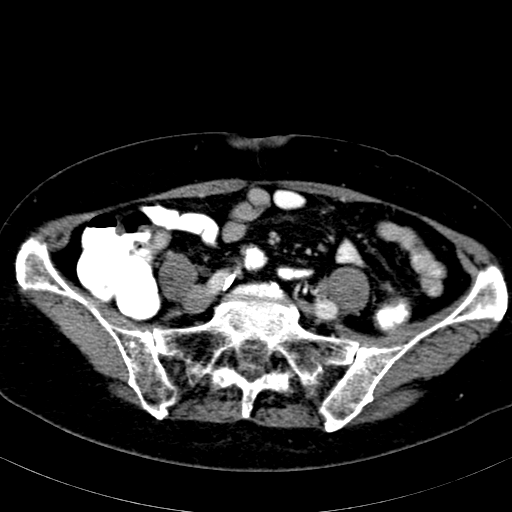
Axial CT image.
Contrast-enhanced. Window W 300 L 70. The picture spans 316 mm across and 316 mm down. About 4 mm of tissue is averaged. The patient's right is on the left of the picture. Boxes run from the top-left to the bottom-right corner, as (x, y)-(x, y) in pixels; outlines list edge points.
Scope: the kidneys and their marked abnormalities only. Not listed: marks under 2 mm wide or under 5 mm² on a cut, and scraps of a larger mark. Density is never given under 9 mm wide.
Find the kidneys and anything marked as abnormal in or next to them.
This slice is roughly 7 cm below the level of the kidneys and shows no kidney.